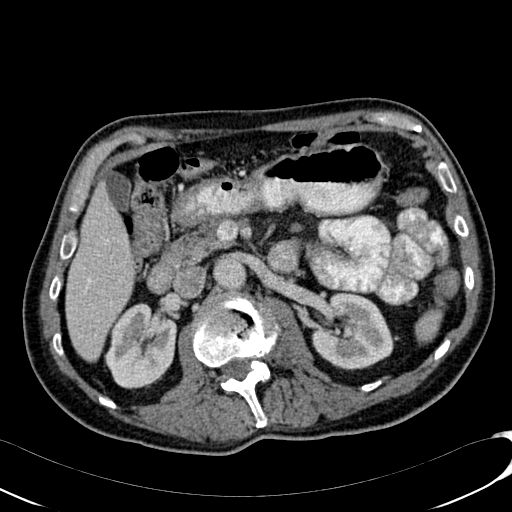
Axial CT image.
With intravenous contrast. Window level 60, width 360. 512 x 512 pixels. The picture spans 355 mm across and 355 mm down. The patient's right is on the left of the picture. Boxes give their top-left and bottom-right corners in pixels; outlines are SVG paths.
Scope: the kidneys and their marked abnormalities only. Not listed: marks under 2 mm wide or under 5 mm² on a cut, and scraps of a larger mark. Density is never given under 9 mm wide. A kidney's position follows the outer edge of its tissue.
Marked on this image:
The right renal parenchyma is at x1=106 y1=303 x2=178 y2=389. Left kidney tissue: x1=312 y1=293 x2=394 y2=370, cut through its middle third.
No focal abnormality is marked in either kidney on this image.